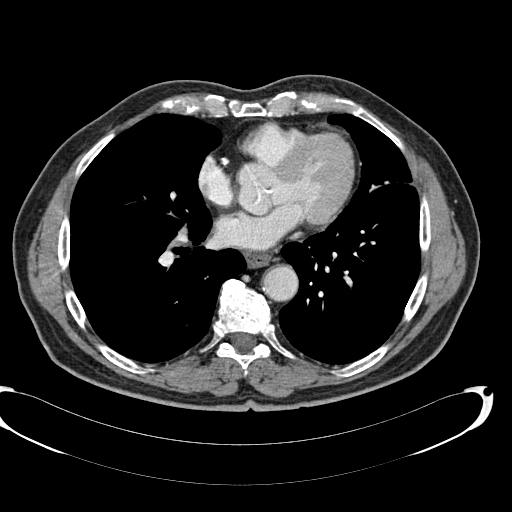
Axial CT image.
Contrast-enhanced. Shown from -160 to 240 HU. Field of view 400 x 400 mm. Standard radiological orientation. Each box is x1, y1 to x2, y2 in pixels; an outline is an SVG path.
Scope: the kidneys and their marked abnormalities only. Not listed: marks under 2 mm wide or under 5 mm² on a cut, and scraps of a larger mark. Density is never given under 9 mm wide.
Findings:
The slice lies above the level of the kidney, by roughly 12 cm; no kidney tissue is cut.